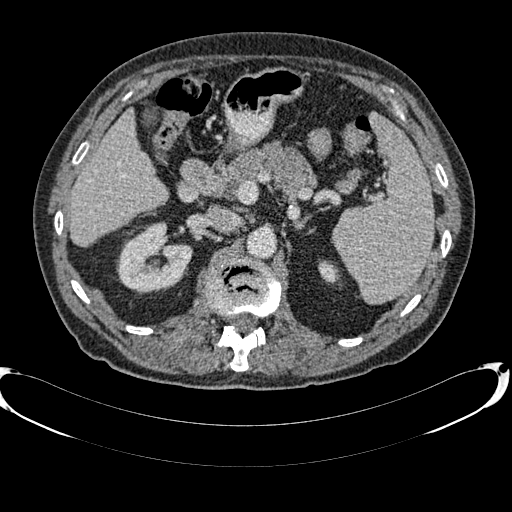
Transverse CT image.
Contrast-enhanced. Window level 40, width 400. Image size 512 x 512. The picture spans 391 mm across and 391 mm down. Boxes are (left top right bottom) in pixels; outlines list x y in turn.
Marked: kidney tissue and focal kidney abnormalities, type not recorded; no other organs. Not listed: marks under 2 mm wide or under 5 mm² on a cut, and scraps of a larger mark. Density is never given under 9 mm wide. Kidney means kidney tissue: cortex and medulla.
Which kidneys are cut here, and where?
The right renal parenchyma is at (117 221 193 294). Left kidney tissue: (316 259 341 285), cut through its upper third.
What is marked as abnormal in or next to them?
No abnormality is recorded in either kidney on this cut.